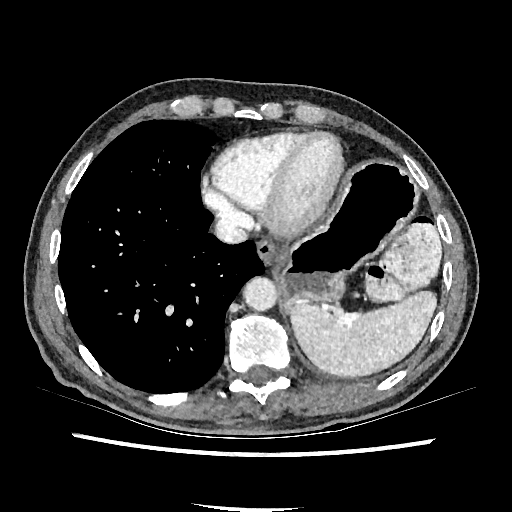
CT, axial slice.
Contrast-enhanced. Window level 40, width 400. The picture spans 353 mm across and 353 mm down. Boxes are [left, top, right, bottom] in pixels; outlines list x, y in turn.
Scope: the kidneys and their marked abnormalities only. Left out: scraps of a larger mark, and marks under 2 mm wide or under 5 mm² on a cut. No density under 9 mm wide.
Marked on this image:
The slice lies above the level of the kidneys, by roughly 3 cm; no kidney tissue is cut.